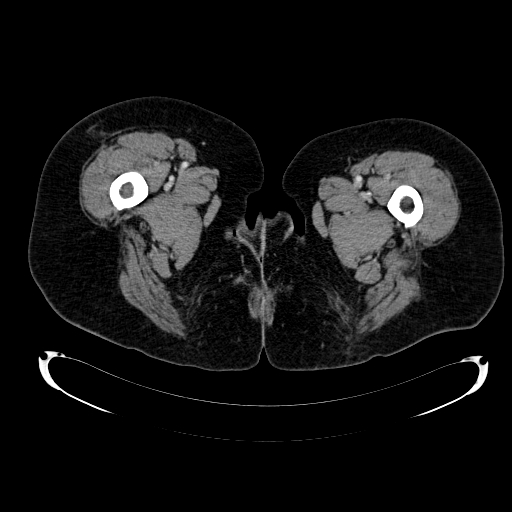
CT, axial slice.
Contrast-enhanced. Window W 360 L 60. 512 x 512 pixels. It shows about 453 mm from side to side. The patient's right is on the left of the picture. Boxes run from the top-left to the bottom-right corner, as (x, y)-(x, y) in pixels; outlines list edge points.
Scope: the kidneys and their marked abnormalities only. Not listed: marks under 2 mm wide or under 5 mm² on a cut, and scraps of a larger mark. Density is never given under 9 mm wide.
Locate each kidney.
This slice is roughly 25 cm below the level of the kidneys and shows no kidney.
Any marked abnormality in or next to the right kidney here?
No.
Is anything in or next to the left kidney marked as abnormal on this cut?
No.